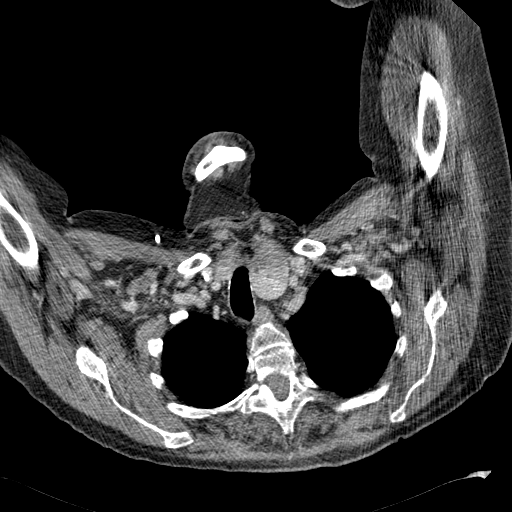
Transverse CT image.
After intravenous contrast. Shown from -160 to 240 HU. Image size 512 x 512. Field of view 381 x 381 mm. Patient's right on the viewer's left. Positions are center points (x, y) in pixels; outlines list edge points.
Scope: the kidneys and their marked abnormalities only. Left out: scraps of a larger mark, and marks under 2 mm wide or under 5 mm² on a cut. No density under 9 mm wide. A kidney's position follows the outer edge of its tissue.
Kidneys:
The slice lies above the level of the kidneys, by roughly 19 cm; no kidney tissue is cut.